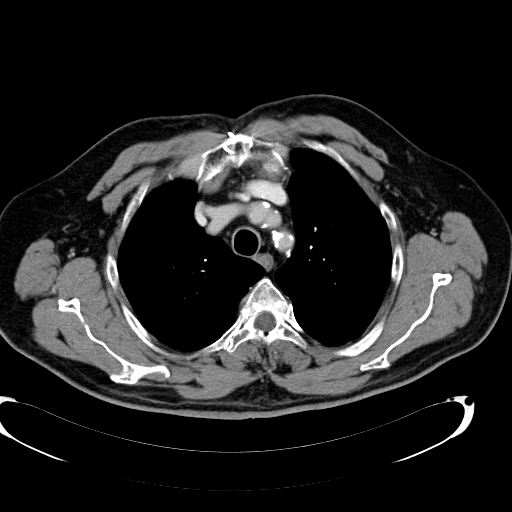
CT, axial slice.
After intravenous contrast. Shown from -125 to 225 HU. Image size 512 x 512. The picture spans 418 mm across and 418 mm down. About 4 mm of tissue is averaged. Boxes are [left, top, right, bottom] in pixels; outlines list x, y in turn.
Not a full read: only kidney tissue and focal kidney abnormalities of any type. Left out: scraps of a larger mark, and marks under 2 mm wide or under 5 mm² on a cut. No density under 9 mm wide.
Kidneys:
The slice lies above the level of the kidneys, by roughly 22 cm; no kidney tissue is cut.